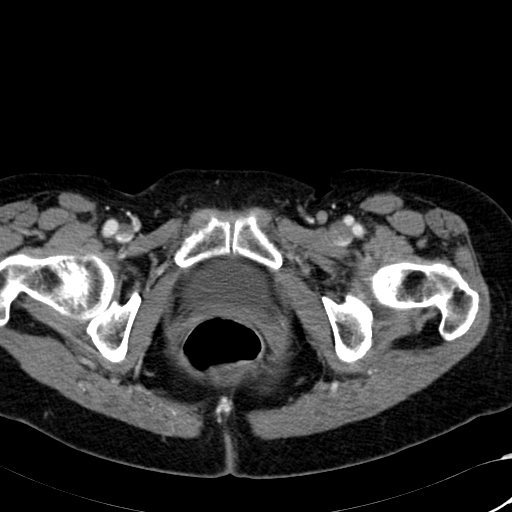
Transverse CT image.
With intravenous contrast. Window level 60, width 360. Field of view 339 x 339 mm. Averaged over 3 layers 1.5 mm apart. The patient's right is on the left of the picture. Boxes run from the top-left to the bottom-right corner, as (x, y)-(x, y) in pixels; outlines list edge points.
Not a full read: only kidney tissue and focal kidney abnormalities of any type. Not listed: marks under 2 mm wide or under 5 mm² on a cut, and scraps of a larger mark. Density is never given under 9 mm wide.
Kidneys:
No kidney is on this slice, which lies roughly 19 cm below the level of the kidney.